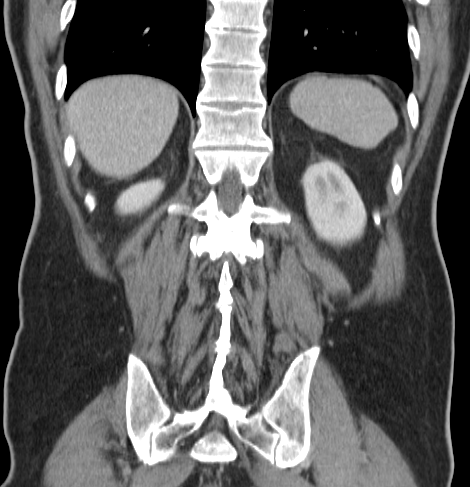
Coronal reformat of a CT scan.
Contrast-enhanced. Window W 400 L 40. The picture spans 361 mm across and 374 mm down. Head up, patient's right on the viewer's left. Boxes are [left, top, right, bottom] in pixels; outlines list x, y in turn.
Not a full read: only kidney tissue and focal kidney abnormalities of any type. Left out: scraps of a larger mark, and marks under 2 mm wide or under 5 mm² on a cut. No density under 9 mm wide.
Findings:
Right kidney [115, 178, 164, 213]. Left kidney tissue: [301, 157, 369, 245].
No focal abnormality is marked in either kidney on this image.